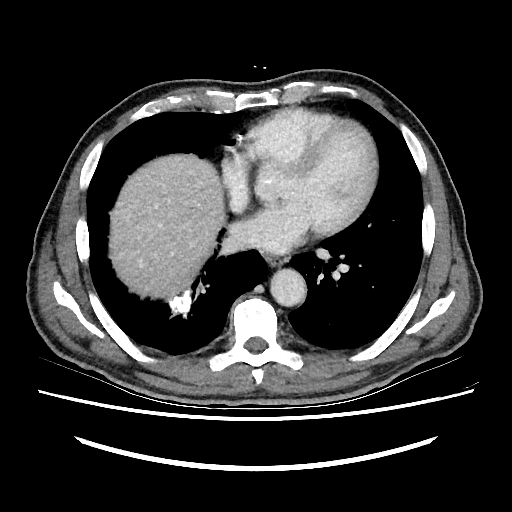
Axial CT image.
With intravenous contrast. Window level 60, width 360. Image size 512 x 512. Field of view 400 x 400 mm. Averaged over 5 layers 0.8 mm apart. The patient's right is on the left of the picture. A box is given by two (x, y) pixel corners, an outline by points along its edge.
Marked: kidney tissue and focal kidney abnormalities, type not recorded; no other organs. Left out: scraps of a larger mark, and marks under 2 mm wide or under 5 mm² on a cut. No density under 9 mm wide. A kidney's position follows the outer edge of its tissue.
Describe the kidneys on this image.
No kidney is on this slice, which lies roughly 9 cm above the level of the kidneys.